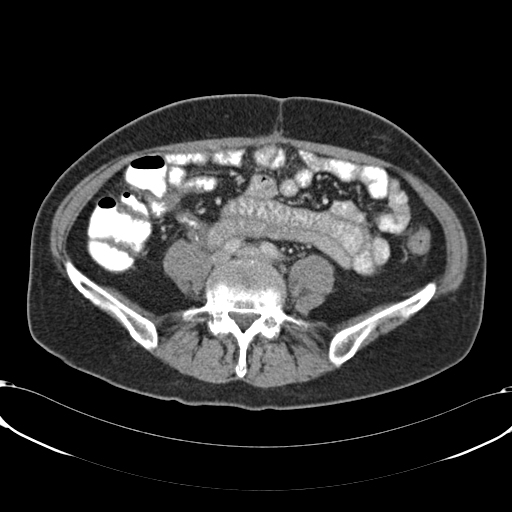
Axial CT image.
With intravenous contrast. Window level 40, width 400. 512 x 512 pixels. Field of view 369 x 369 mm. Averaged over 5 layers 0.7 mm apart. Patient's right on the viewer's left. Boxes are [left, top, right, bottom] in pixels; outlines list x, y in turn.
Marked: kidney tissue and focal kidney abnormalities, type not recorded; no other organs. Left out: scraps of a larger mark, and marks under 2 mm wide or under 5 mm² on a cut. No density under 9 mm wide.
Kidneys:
This slice is roughly 4 cm below the level of the kidneys and shows no kidney.